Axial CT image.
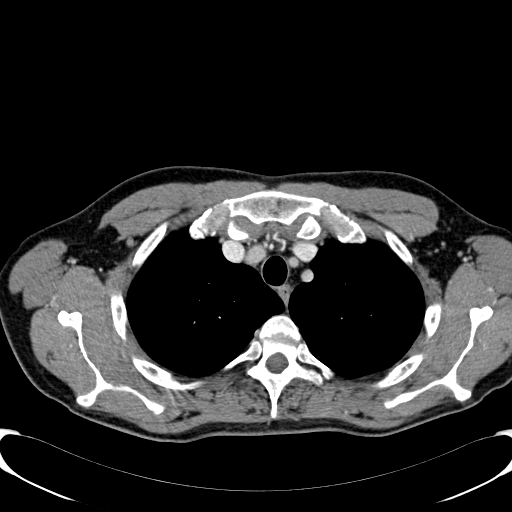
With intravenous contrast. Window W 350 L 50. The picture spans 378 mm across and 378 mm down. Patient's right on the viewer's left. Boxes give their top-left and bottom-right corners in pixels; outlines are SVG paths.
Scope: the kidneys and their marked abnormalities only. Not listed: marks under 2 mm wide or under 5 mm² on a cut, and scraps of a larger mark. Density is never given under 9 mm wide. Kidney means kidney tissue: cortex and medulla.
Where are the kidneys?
This slice is roughly 25 cm above the level of the kidney and shows no kidney.
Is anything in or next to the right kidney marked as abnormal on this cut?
No.
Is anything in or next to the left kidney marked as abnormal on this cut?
No.